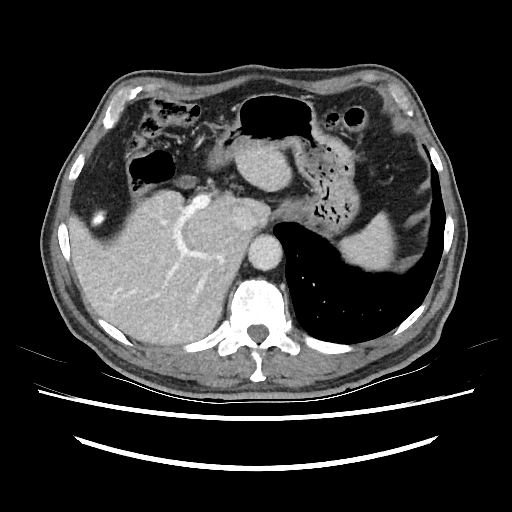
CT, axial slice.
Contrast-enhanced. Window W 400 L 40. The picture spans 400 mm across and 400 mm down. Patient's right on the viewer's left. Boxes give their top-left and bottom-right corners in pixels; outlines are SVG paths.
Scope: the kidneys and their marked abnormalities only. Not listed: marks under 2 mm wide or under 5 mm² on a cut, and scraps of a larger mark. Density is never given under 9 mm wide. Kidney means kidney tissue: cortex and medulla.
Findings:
This slice is less than 3 cm above the level of the kidneys and shows no kidney.